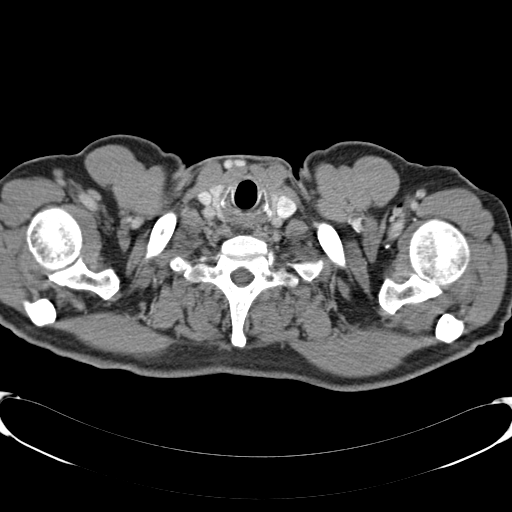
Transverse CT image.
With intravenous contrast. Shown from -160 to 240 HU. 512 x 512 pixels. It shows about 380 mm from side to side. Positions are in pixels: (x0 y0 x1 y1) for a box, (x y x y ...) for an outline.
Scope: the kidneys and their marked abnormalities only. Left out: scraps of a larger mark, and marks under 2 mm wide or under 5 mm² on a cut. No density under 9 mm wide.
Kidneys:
No kidney is on this slice, which lies roughly 29 cm above the level of the kidneys.